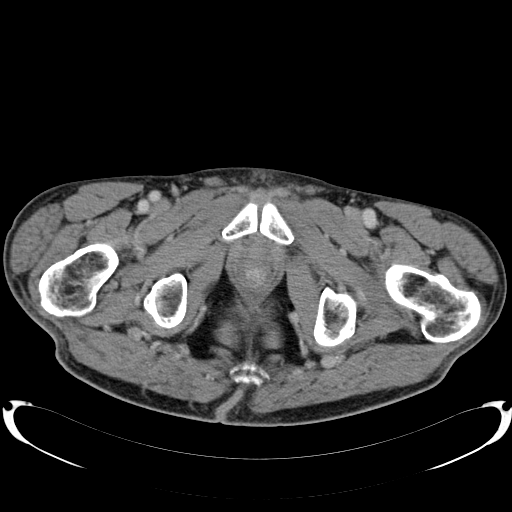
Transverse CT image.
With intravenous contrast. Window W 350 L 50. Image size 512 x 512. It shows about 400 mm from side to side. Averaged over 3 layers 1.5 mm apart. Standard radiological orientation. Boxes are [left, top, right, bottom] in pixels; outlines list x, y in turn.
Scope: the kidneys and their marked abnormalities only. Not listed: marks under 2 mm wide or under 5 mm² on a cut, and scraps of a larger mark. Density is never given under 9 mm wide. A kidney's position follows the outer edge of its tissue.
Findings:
This slice is about 18 cm below the level of the kidneys and shows no kidney.